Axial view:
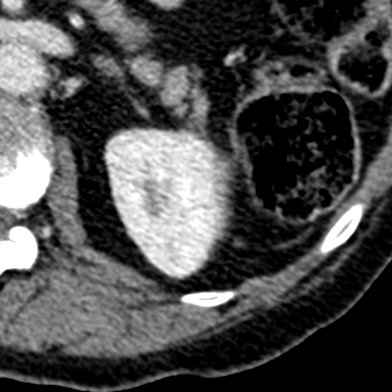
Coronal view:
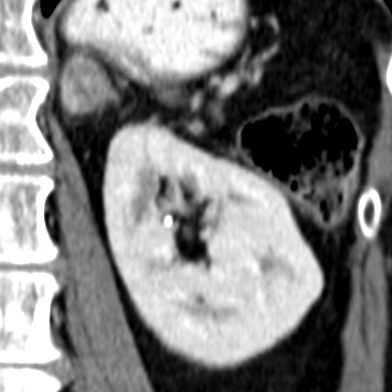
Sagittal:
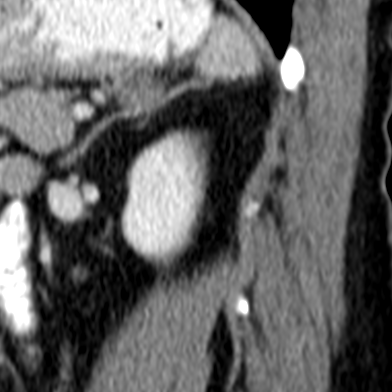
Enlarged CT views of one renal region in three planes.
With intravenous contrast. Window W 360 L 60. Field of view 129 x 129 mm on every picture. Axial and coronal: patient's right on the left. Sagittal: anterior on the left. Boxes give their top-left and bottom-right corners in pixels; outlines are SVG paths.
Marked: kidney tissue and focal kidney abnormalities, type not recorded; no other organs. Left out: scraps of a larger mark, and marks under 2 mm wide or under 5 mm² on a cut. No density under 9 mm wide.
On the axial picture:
Left kidney tissue: outline M130 130H171L183 134L202 136L214 146L223 160L227 224L222 235L214 243L206 261L189 274V278H174L157 267V263L146 254L128 230L124 221L122 219L120 220V213L114 202L111 184L107 174L105 151L118 134H124Z; the slice crosses its upper third.
The left kidney shows no marked focal lesion here.
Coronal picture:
Left kidney tissue: outline M136 123L163 127L172 131L178 138L194 145L212 157L221 158L238 167H244L249 171L255 172L271 182L286 201L291 215L323 273L324 283L320 296L277 343L235 363L224 366L204 365L174 352L164 345L157 338L153 329L142 315L122 281L120 271L113 256L107 234L104 203L107 155L110 146L114 138L120 132Z.
The left kidney shows no marked focal lesion here.
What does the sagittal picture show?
Left kidney tissue: outline M176 135L191 136L193 142L199 148L204 167V184L196 217L187 240L172 258L157 259L141 254L128 242L124 231L127 194L132 176V168L141 156L153 146L162 143L168 137Z.
No focal lesion is recorded in the left kidney on this cut.